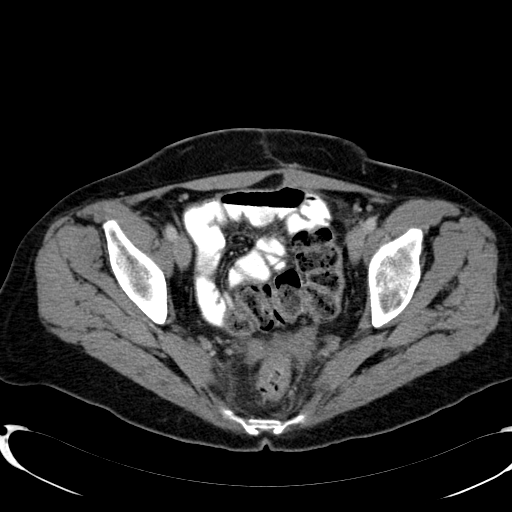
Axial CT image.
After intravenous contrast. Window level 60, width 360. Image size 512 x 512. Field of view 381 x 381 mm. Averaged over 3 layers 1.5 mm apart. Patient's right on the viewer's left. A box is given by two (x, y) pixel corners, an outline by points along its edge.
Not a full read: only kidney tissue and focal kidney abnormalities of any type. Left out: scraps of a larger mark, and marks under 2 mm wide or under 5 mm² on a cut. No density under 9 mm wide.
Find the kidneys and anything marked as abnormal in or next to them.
No kidney is on this slice, which lies roughly 12 cm below the level of the kidneys.